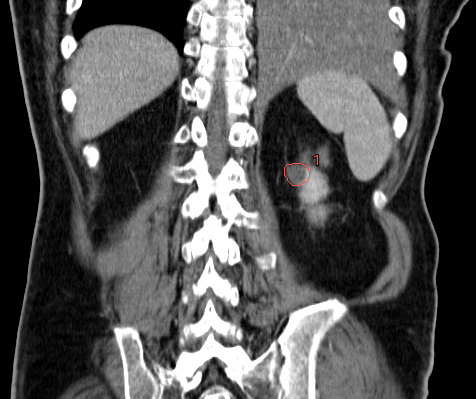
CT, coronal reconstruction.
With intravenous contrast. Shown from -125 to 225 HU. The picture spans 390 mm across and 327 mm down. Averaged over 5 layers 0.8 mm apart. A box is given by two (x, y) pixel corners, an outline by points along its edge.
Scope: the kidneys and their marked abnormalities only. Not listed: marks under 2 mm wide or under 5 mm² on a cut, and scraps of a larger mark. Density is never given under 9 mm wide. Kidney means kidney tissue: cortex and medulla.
No right kidney on this image. Left kidney tissue: in two parts, outline (308, 168) (315, 169) (325, 178) (328, 188) (328, 193) (326, 197) (323, 198) (316, 205) (309, 205) (304, 202) (300, 193) (301, 192) (301, 188) (295, 186) (297, 183) (301, 183) (307, 178) and (310, 204)-(328, 220).
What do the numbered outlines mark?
1. The left kidney has an abnormality of 20 mm, medial part, mean about 20 HU, darker than the nearby kidney tissue (about 105 HU).